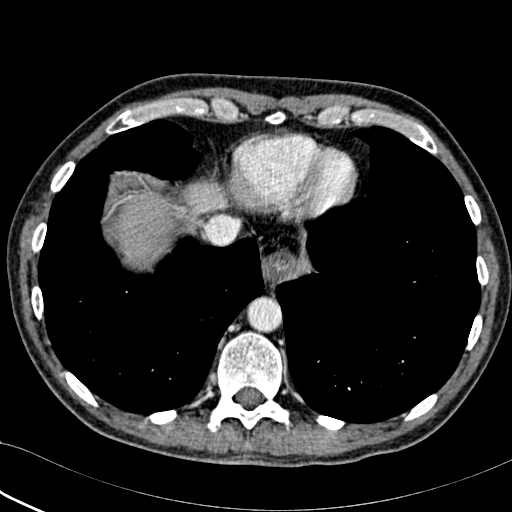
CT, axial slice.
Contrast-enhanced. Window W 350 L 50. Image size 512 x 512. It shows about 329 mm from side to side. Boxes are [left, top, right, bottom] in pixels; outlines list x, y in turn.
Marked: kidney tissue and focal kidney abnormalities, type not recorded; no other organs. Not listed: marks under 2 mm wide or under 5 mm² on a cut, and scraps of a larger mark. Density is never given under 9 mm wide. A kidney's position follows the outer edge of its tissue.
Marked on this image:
This slice is roughly 4 cm above the level of the kidney and shows no kidney.